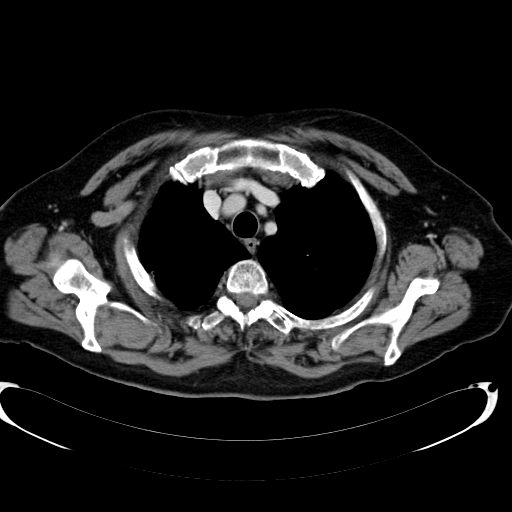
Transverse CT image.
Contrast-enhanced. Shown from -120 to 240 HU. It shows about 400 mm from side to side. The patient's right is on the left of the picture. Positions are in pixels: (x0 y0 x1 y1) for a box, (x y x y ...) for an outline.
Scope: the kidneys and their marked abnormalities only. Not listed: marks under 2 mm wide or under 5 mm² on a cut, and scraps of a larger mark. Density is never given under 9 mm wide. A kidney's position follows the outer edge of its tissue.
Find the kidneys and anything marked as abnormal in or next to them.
The slice lies above the level of the kidneys, by about 26 cm; no kidney tissue is cut.